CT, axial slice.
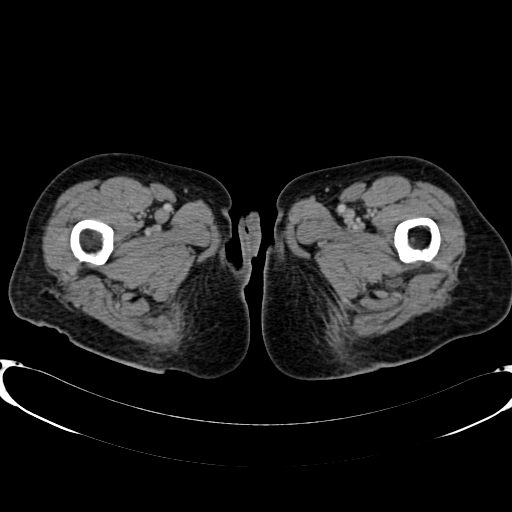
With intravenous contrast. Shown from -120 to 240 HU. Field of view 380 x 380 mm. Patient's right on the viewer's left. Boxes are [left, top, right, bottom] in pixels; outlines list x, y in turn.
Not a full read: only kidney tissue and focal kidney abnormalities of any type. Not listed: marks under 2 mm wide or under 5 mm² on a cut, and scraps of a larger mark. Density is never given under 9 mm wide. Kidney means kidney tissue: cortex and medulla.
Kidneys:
No kidney is on this slice, which lies roughly 23 cm below the level of the kidneys.